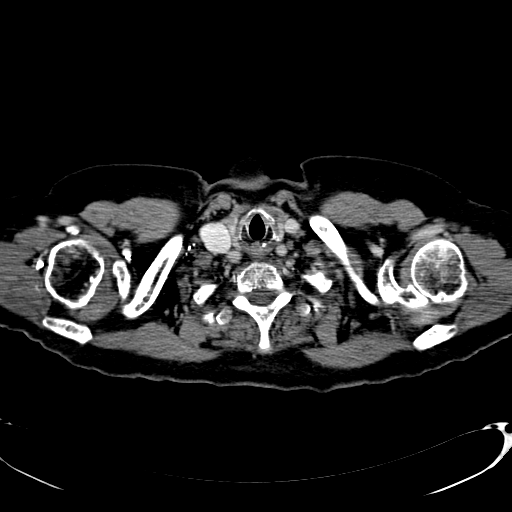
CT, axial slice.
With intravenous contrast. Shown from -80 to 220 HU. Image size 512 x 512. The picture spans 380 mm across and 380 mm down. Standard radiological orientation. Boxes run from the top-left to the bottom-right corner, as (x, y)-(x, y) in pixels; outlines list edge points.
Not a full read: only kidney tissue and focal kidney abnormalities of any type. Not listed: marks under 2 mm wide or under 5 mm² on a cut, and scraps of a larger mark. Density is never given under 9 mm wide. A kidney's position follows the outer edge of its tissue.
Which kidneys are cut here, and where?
No kidney is on this slice, which lies about 27 cm above the level of the kidneys.
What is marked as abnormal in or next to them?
None.